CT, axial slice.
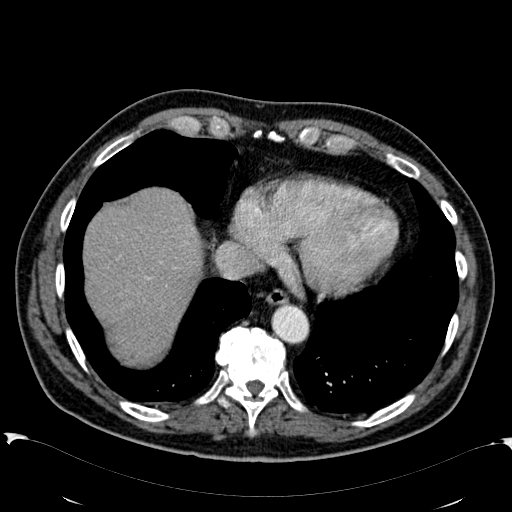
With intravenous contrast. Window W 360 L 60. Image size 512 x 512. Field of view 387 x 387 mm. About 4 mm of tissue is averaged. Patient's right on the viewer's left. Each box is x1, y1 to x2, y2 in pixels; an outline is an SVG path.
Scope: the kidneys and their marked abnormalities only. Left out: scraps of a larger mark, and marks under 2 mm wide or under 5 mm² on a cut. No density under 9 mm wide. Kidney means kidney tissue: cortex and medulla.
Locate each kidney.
This slice is roughly 5 cm above the level of the kidneys and shows no kidney.
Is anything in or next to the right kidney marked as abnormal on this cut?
No.
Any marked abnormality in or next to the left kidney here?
No.